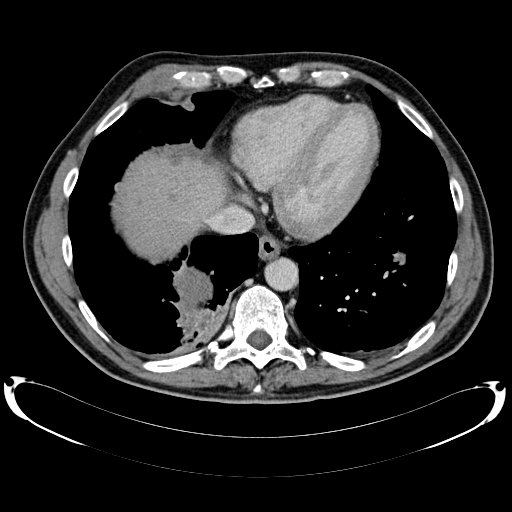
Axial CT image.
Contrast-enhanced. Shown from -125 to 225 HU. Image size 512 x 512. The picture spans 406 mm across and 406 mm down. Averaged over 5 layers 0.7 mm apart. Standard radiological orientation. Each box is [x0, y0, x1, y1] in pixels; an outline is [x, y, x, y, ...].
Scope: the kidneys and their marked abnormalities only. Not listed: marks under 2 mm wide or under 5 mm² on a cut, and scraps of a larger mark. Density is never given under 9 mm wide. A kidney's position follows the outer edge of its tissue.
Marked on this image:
This slice is roughly 6 cm above the level of the kidneys and shows no kidney.